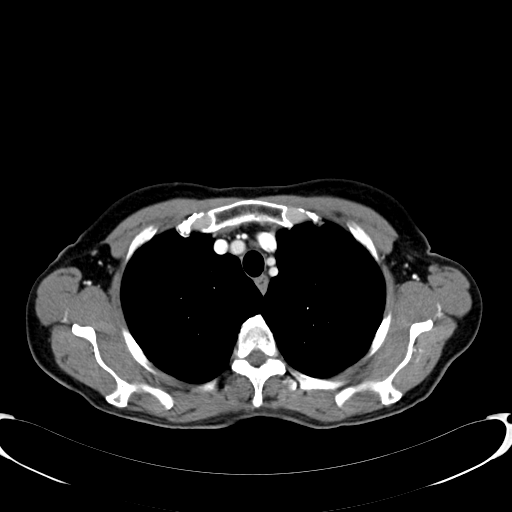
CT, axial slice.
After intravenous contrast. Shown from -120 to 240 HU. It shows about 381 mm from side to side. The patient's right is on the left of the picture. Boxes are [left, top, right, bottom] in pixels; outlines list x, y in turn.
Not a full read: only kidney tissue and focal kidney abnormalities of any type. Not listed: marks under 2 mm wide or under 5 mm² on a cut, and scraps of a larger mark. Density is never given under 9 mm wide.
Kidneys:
This slice is roughly 23 cm above the level of the kidneys and shows no kidney.